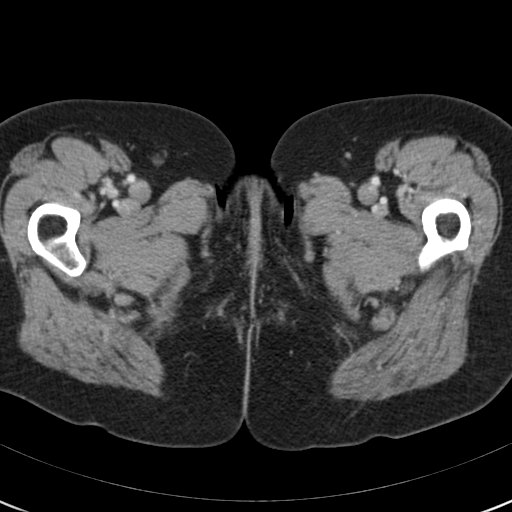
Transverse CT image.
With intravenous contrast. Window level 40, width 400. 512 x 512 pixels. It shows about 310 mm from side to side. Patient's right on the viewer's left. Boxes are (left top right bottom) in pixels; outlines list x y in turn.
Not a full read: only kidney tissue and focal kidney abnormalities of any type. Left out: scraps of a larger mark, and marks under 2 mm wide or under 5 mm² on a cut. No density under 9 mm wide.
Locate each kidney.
No kidney is on this slice, which lies about 27 cm below the level of the kidneys.
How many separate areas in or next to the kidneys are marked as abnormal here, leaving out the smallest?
None.